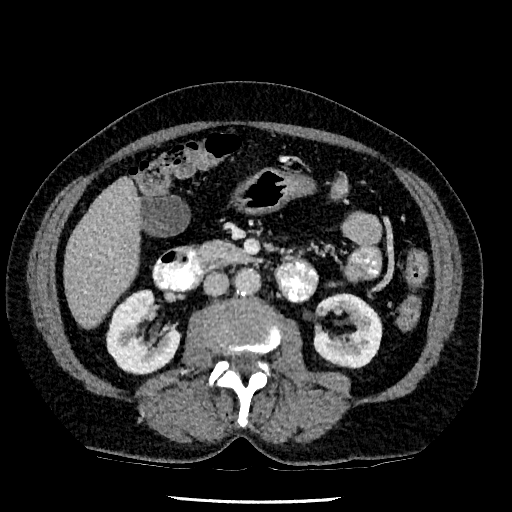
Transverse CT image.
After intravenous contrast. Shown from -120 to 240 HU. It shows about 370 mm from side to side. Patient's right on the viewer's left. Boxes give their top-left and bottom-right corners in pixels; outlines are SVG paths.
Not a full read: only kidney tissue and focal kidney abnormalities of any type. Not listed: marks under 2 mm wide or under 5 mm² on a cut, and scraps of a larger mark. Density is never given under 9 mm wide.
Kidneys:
Right kidney tissue: x1=105 y1=289 x2=181 y2=376, cut through its mid portion. Left kidney tissue: x1=312 y1=292 x2=384 y2=369.
No abnormality is recorded in either kidney on this cut.